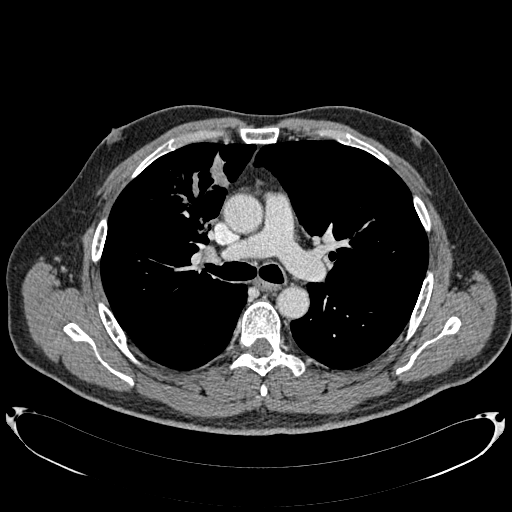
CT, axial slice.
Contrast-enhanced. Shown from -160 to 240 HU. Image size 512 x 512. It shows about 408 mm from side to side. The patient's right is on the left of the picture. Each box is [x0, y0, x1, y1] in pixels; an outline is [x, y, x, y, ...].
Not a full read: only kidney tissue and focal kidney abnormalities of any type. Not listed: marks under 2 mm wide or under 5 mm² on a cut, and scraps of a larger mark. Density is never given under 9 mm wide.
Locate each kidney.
No kidney is on this slice, which lies about 19 cm above the level of the kidneys.
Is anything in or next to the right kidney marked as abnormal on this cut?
No.
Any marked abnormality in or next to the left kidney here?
No.